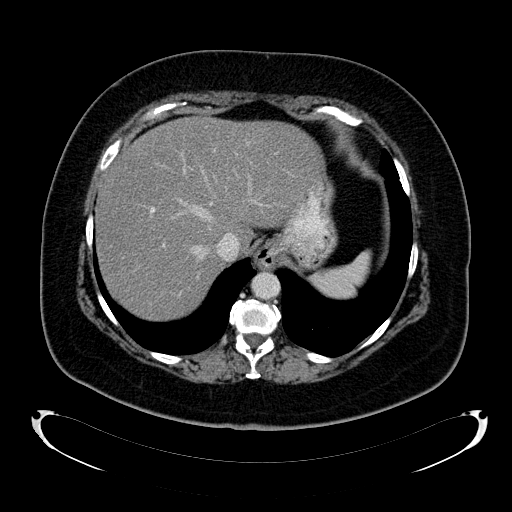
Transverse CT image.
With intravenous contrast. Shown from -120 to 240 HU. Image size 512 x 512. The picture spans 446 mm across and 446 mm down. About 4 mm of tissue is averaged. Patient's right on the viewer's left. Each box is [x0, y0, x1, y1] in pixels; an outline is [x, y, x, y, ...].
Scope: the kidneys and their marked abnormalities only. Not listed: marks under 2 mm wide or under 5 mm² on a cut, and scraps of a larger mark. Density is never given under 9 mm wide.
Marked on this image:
The slice lies above the level of the kidneys, by roughly 5 cm; no kidney tissue is cut.